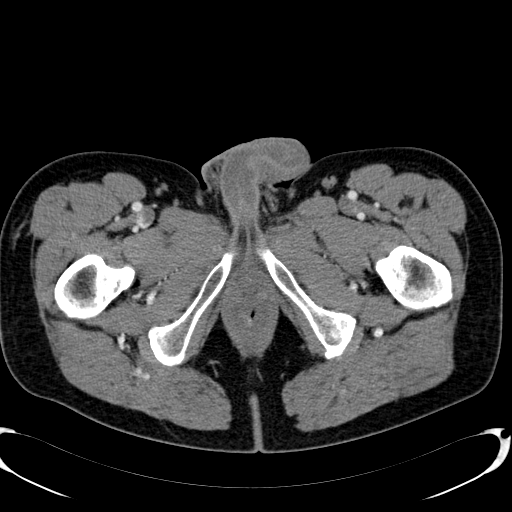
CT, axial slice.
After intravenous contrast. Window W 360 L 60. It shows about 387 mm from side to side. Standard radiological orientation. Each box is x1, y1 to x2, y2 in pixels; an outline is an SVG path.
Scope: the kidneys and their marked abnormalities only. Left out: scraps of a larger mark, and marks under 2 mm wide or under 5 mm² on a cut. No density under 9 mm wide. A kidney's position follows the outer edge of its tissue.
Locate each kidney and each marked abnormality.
No kidney is on this slice, which lies roughly 27 cm below the level of the kidney.